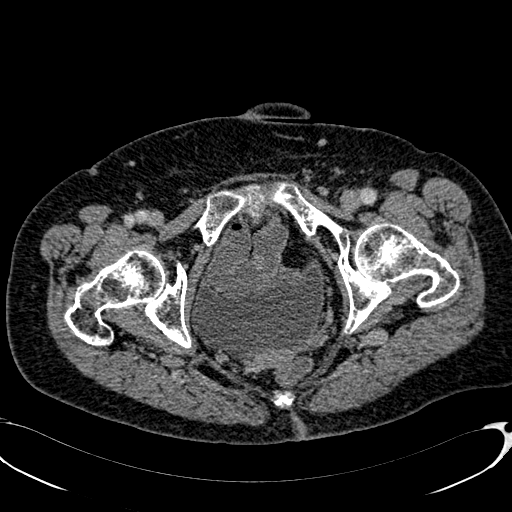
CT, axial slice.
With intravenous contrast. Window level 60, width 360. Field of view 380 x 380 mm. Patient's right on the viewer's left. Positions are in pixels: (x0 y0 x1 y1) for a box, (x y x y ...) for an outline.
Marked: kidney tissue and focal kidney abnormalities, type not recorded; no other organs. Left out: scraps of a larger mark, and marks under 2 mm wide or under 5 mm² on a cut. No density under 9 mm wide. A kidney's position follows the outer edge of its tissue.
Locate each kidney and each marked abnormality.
This slice is roughly 13 cm below the level of the kidneys and shows no kidney.